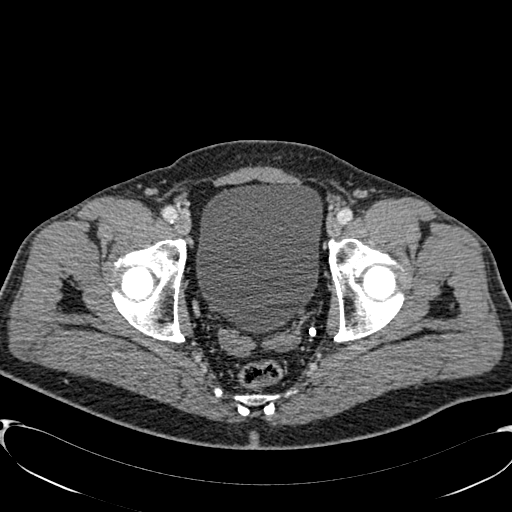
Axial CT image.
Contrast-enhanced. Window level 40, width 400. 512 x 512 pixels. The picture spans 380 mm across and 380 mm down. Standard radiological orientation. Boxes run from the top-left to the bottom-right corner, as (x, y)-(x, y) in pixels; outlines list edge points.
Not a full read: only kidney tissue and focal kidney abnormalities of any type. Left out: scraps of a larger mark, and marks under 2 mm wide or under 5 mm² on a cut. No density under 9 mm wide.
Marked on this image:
No kidney is on this slice, which lies roughly 16 cm below the level of the kidney.